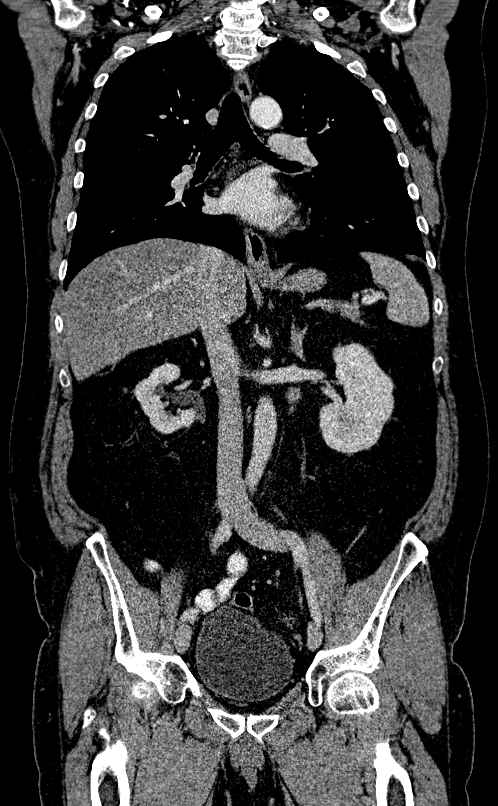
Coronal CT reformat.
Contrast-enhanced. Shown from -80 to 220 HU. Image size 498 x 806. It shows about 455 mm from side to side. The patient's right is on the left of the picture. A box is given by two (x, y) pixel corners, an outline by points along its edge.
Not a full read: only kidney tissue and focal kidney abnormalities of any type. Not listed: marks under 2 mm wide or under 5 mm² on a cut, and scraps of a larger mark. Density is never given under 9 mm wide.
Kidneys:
Right kidney tissue: outline (164, 364) (174, 364) (180, 368) (180, 375) (176, 380) (167, 385) (157, 387) (155, 389) (162, 397) (165, 411) (173, 416) (176, 416) (184, 410) (189, 410) (194, 408) (196, 413) (196, 418) (189, 426) (168, 434) (160, 433) (154, 429) (143, 412) (140, 402) (135, 396) (135, 388) (137, 384) (144, 380) (152, 372) (153, 369). Left kidney tissue: outline (352, 343) (368, 349) (375, 358) (378, 366) (386, 374) (391, 376) (393, 384) (393, 410) (392, 416) (384, 425) (384, 429) (380, 435) (378, 442) (373, 447) (367, 450) (360, 451) (353, 455) (346, 455) (330, 448) (325, 443) (322, 438) (321, 427) (318, 417) (323, 405) (343, 404) (347, 401) (343, 387) (336, 376) (337, 371) (333, 358) (336, 346).
No focal abnormality is marked in either kidney on this image.